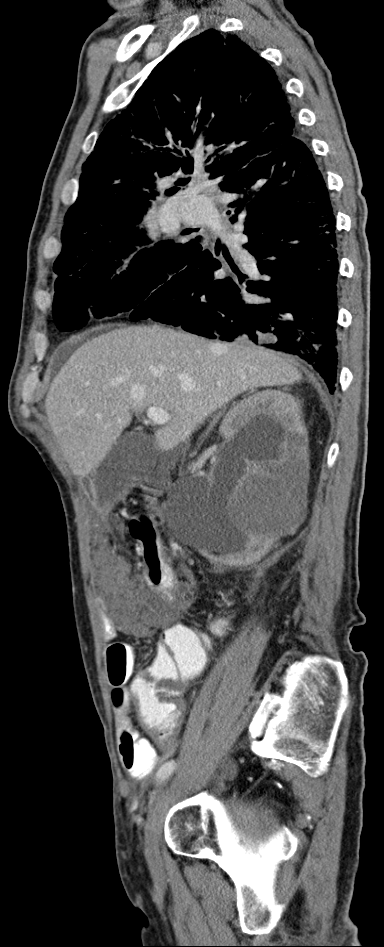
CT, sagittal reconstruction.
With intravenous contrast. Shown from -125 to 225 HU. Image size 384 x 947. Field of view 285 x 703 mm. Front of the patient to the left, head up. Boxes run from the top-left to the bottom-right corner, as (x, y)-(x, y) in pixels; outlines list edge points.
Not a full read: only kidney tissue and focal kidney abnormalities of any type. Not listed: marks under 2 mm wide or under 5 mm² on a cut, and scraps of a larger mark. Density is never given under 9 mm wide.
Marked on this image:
Right kidney tissue: in two parts, outline (297, 527) (298, 529) (294, 532) (282, 537) (278, 541) (278, 543) (258, 563) (251, 566) (218, 567) (216, 566) (215, 561) (213, 559) (202, 555) (200, 551) (207, 550) (211, 555) (231, 553) (237, 551) (242, 547) (248, 538) (248, 534) (264, 535) (271, 532) (285, 532) (291, 528) and outline (266, 390) (277, 390) (284, 392) (295, 400) (296, 406) (302, 414) (305, 422) (305, 427) (309, 440) (308, 454) (287, 454) (285, 449) (291, 445) (284, 441) (284, 435) (275, 421) (267, 416) (258, 417) (252, 423) (235, 435) (225, 436) (222, 434) (225, 418) (231, 408) (237, 402) (247, 396).
| Finding | Site and notes | Size | Density | Location |
|---|---|---|---|---|
| focal abnormality, right kidney | - | 77 x 60 mm | mean about 30 HU | outline (289, 453) (310, 454) (309, 471) (307, 474) (308, 491) (306, 494) (306, 514) (302, 524) (287, 532) (273, 532) (266, 535) (248, 534) (245, 531) (238, 529) (234, 526) (226, 512) (226, 504) (231, 493) (231, 487) (243, 475) (245, 467) (248, 463) (275, 459) (277, 456) |